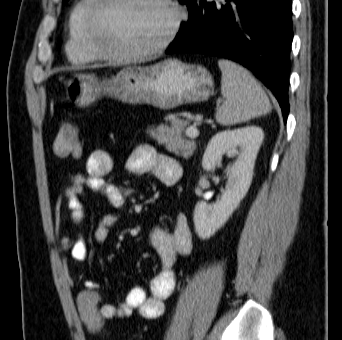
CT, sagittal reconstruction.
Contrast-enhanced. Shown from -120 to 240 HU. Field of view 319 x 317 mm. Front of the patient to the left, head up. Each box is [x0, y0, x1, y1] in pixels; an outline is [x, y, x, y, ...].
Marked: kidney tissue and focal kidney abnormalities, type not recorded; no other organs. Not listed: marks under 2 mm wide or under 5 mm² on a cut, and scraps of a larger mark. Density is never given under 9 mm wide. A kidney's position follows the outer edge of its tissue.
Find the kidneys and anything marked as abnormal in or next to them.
Left kidney tissue: [192, 124, 266, 240].
No focal abnormality is recorded in the left kidney on this cut.